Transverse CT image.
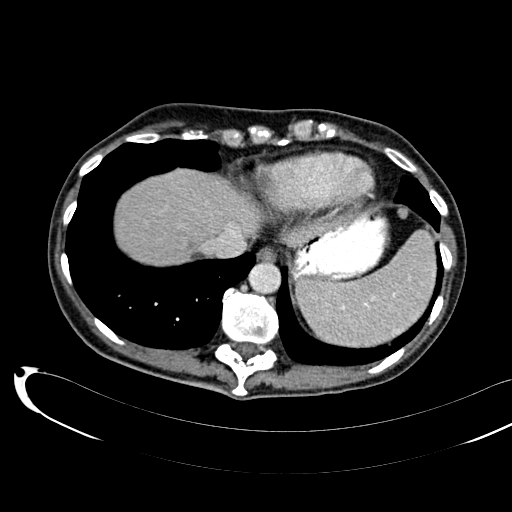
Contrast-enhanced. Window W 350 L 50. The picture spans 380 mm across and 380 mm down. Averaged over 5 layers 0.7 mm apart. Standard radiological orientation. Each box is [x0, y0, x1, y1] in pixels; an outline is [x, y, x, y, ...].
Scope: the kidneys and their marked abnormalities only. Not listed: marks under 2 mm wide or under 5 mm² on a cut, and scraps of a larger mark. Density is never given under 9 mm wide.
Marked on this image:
This slice is less than 3 cm above the level of the kidneys and shows no kidney.